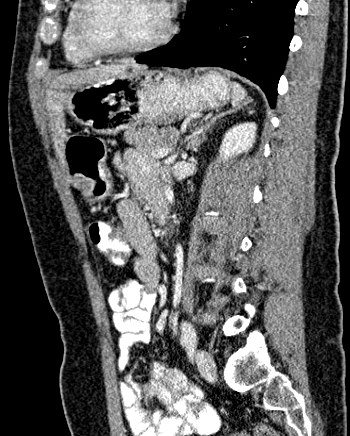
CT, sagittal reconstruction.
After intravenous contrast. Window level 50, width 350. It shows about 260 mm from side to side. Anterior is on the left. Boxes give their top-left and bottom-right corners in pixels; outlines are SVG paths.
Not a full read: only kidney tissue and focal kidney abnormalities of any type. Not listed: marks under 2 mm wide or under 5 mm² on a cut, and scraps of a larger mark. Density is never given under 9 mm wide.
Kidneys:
Left kidney tissue: outline M248 123H254L255 127L254 141L246 151H241L234 156L230 154L224 156L222 154V144L225 141V138L228 132L233 128L242 124Z.
The left kidney shows no marked lesion here.